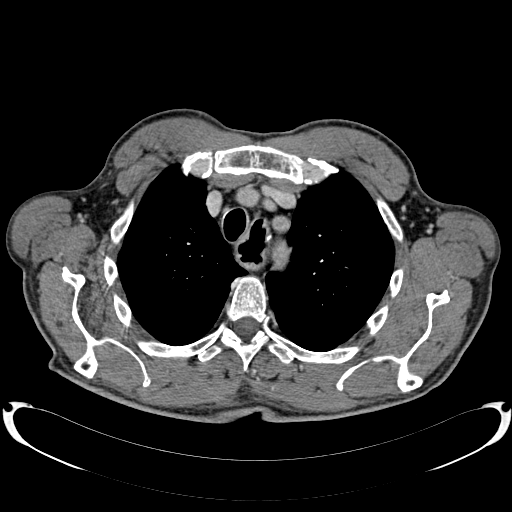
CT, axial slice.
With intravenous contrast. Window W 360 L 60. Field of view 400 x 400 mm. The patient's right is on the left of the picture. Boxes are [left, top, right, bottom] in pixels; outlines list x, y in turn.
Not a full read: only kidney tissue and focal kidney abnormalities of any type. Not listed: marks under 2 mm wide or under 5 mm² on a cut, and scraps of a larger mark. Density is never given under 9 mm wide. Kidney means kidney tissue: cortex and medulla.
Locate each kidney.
This slice is roughly 17 cm above the level of the kidneys and shows no kidney.
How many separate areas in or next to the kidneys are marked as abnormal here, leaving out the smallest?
None.